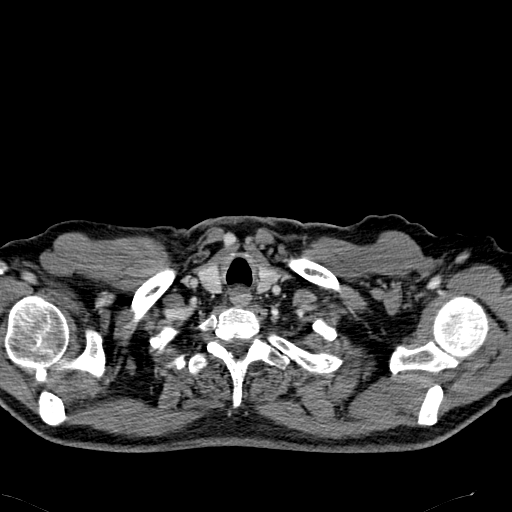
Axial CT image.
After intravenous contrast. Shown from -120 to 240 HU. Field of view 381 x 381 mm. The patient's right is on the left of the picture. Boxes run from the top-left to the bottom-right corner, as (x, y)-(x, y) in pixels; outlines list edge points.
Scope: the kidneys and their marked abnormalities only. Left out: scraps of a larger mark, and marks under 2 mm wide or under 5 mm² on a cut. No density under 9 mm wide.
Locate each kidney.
This slice is roughly 26 cm above the level of the kidneys and shows no kidney.
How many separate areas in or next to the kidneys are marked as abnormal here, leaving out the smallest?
None.